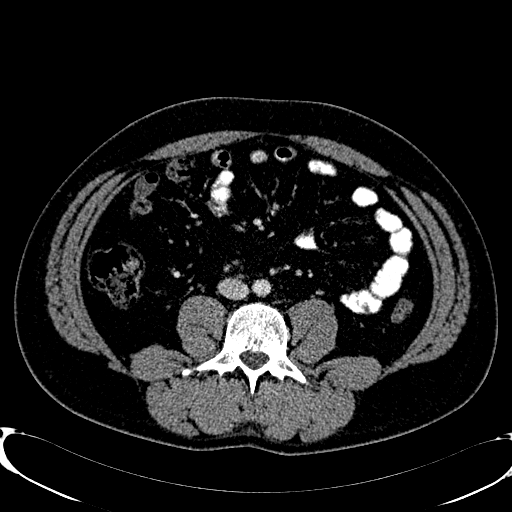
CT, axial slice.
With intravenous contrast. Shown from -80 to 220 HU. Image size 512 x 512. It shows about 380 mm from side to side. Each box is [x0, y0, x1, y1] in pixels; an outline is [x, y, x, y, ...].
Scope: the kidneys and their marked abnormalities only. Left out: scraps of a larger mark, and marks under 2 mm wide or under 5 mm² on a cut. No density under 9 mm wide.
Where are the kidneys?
This slice is roughly 3 cm below the level of the kidneys and shows no kidney.
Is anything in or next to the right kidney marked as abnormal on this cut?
No.
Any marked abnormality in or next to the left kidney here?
No.